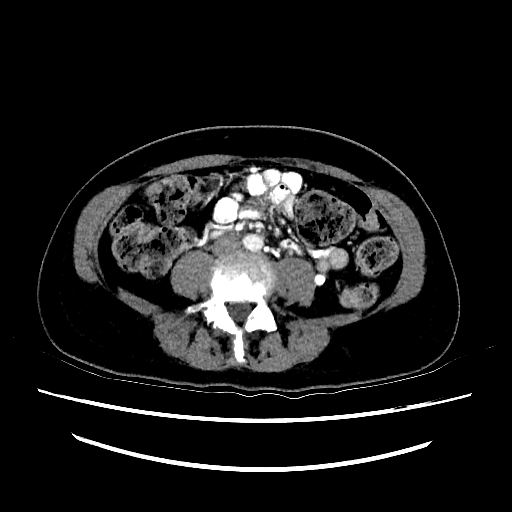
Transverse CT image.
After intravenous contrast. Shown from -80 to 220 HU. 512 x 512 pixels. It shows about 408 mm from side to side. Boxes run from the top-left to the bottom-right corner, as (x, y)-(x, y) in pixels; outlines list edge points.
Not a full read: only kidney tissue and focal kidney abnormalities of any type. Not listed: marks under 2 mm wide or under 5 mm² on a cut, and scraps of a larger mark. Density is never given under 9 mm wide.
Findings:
No kidney is on this slice, which lies less than 3 cm below the level of the kidneys.